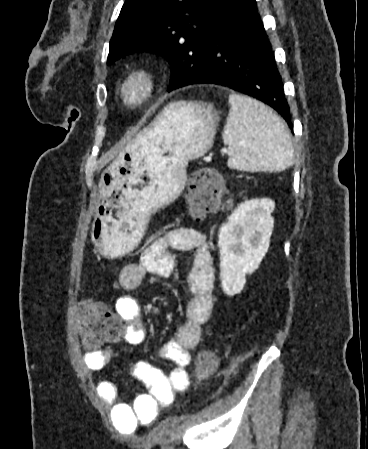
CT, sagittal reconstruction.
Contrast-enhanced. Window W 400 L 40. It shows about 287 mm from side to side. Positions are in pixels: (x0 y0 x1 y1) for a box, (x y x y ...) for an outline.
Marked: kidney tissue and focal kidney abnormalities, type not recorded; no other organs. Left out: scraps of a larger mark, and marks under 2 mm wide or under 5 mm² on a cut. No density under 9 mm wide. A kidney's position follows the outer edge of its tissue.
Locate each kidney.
Left kidney tissue: (216 197 277 298).
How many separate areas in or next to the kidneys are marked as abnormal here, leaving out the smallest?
None.
No abnormality is recorded in the left kidney on this cut.